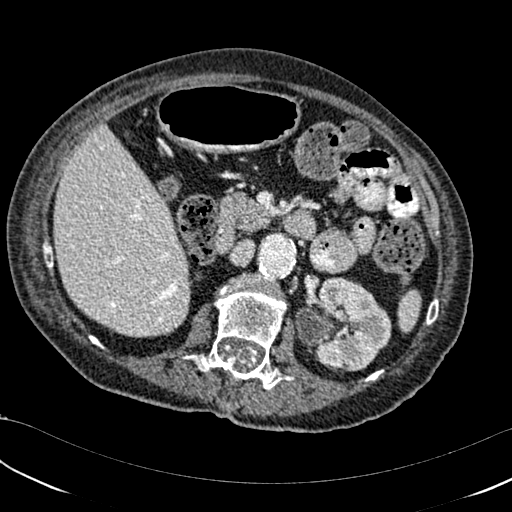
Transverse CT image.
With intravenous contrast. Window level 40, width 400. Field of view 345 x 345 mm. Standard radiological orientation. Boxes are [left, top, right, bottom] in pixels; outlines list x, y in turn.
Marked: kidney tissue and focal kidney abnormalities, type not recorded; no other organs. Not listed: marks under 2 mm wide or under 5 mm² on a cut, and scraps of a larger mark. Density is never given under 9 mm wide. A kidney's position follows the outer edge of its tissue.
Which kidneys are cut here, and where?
The right kidney is absent. Left kidney [316, 276, 393, 373], at the level of its middle third.
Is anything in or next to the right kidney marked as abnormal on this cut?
No.
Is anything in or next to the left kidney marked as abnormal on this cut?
No. No lesion is recorded in the left kidney on this cut.